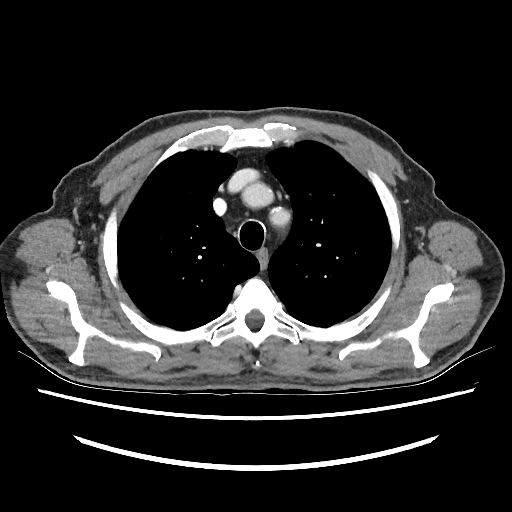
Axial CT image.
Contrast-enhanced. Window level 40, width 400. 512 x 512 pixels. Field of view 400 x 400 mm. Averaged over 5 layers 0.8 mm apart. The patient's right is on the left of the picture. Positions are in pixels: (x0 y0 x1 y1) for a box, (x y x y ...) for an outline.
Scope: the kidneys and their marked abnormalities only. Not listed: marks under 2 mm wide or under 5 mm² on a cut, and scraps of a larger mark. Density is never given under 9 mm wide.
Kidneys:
The slice lies above the level of the kidneys, by roughly 19 cm; no kidney tissue is cut.